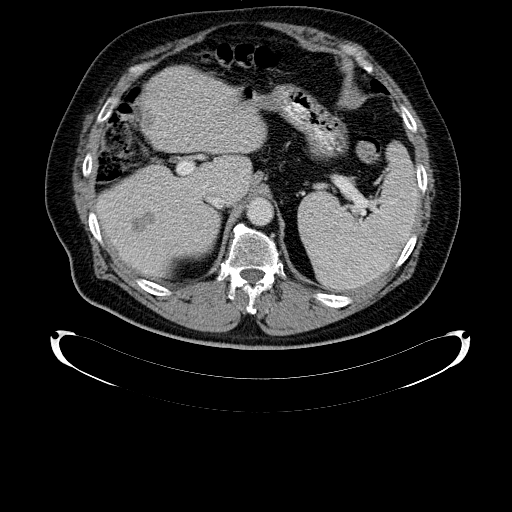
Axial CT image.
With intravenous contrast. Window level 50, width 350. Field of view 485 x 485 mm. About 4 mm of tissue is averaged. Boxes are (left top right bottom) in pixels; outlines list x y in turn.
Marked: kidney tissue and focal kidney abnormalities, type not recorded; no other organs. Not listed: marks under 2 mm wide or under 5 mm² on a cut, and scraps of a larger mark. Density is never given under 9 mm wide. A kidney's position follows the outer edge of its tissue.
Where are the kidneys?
The slice lies above the level of the kidneys, by less than 3 cm; no kidney tissue is cut.
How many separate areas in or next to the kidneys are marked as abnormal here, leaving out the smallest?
None.